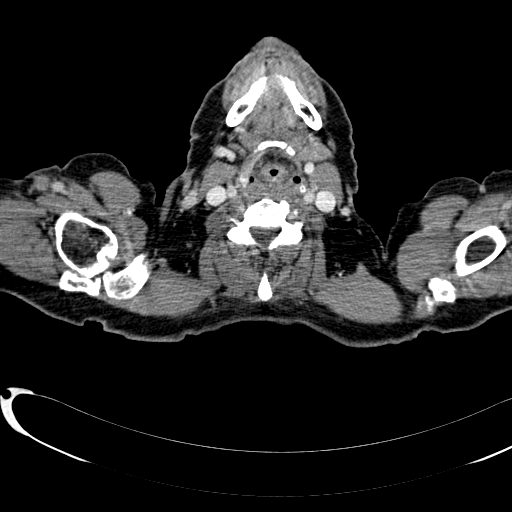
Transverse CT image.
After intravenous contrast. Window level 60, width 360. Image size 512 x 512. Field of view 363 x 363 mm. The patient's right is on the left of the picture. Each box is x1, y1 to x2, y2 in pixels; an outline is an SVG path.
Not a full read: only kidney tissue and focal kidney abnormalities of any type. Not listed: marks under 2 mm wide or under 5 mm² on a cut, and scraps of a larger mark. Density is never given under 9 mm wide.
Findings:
No kidney is on this slice, which lies roughly 28 cm above the level of the kidneys.